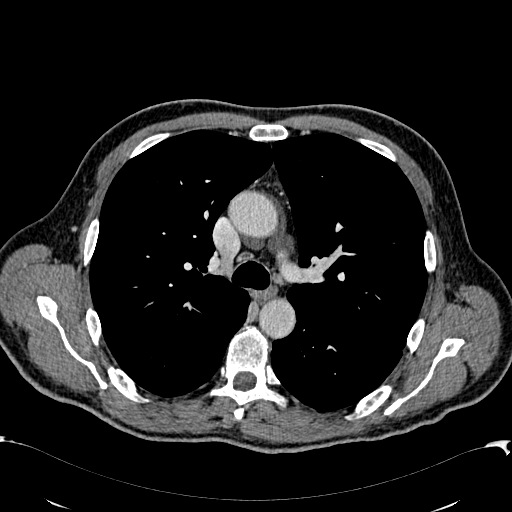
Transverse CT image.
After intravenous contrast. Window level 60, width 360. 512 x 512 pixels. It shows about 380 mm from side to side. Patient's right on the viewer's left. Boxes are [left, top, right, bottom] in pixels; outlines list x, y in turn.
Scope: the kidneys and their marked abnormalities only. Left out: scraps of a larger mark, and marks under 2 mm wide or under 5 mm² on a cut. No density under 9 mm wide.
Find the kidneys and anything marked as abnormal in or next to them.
No kidney is on this slice, which lies about 15 cm above the level of the kidneys.